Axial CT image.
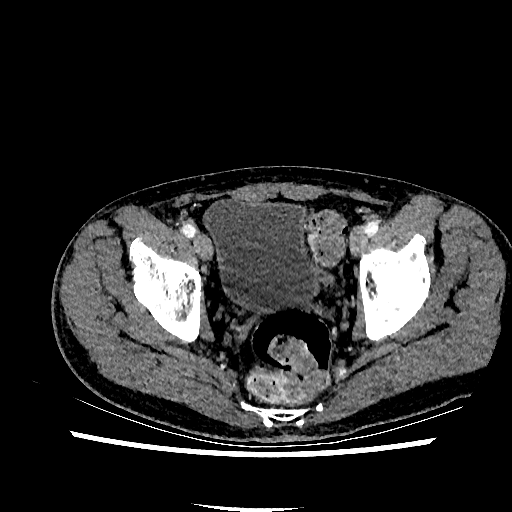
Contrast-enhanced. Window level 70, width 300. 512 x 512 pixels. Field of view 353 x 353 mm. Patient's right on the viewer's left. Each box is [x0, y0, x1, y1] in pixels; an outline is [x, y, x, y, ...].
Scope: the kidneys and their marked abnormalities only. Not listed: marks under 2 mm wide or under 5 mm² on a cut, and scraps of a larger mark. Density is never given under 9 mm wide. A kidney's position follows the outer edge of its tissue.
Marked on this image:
No kidney is on this slice, which lies roughly 15 cm below the level of the kidneys.